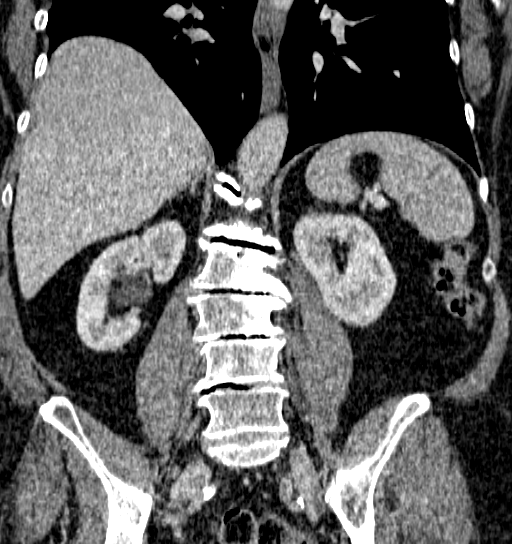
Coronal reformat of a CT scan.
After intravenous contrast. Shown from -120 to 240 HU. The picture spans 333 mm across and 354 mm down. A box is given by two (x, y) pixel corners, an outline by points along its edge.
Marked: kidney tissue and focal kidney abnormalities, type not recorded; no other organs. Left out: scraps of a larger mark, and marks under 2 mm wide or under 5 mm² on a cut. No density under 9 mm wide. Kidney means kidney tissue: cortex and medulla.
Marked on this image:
Right kidney (75, 219)-(188, 353). Left kidney tissue: (292, 210)-(397, 327).
No focal abnormality is marked in either kidney on this image.